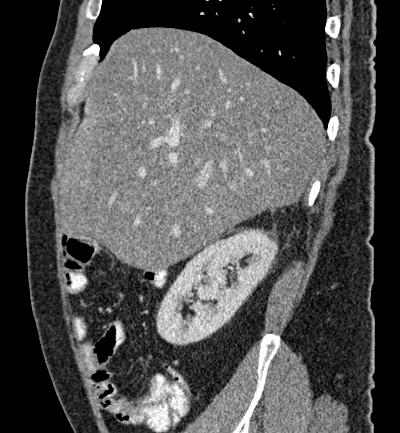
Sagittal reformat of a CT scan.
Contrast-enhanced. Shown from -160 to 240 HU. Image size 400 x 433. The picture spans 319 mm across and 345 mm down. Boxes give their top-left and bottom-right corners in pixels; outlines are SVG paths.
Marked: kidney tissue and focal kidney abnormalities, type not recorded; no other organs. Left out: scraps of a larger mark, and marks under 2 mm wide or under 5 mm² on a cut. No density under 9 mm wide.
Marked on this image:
The right renal parenchyma is at x1=155 y1=227 x2=279 y2=347.
No focal abnormality is marked in the right kidney on this image.